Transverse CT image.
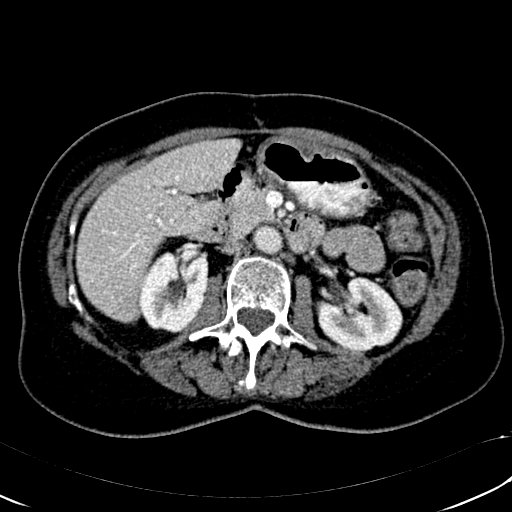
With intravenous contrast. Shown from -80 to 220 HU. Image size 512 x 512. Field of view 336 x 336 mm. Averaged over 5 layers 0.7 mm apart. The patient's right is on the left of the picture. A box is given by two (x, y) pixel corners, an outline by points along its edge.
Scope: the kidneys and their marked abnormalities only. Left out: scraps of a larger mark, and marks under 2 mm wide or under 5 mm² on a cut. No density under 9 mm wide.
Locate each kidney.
Right kidney tissue: outline (167, 253) (175, 255) (177, 259) (177, 279) (170, 283) (170, 288) (180, 297) (183, 297) (186, 293) (186, 284) (183, 278) (181, 277) (181, 267) (185, 260) (194, 256) (203, 255) (207, 259) (208, 264) (208, 287) (204, 295) (203, 303) (199, 311) (178, 333) (166, 331) (166, 329) (153, 329) (145, 318) (140, 304) (141, 286) (150, 268) (160, 256). Left kidney tissue: outline (362, 277) (364, 279) (371, 281) (391, 296) (400, 310) (402, 320) (399, 331) (390, 343) (385, 346) (375, 346) (370, 350) (357, 351) (348, 349) (346, 346) (334, 342) (324, 334) (324, 331) (321, 329) (319, 325) (319, 314) (317, 306) (319, 302) (326, 302) (334, 307) (341, 309) (344, 314) (349, 318) (353, 318) (355, 316) (363, 314) (369, 315) (370, 311) (368, 307) (364, 303) (363, 304) (354, 302) (352, 300) (351, 291) (348, 288) (349, 283) (352, 280), at the level of its mid portion.
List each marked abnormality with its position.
No lesion is recorded in either kidney on this cut.